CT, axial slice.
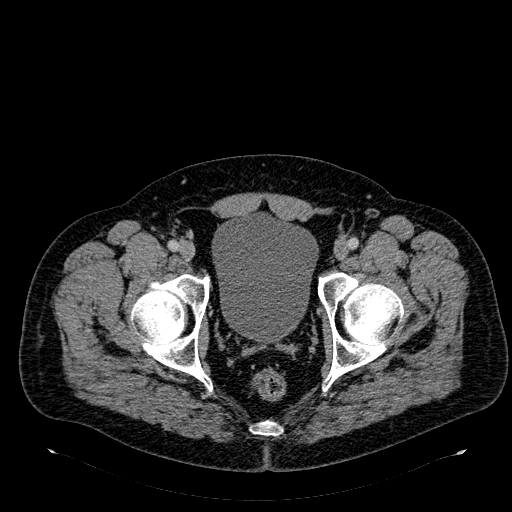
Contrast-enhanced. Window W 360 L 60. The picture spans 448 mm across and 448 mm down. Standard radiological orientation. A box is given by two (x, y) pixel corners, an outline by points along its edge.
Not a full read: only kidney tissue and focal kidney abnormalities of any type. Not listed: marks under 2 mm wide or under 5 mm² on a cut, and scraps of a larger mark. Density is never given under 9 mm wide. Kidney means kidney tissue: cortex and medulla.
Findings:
The slice lies below the level of the kidneys, by about 20 cm; no kidney tissue is cut.